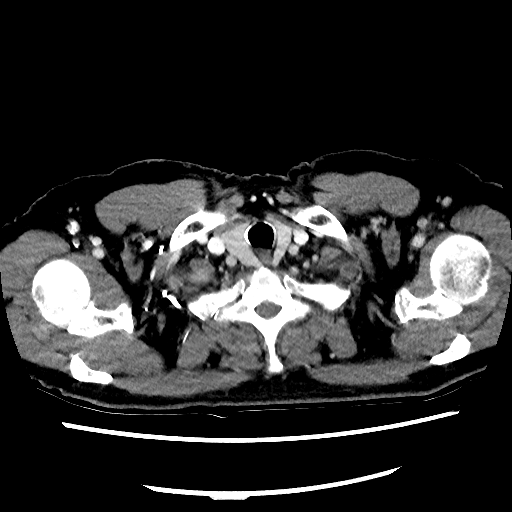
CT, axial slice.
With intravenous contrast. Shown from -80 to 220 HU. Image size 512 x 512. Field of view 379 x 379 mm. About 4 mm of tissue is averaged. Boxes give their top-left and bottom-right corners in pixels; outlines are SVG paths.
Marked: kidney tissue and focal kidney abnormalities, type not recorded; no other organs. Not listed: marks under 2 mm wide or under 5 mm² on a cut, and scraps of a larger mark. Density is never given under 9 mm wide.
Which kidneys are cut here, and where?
No kidney is on this slice, which lies about 28 cm above the level of the kidneys.
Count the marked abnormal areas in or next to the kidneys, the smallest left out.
None.